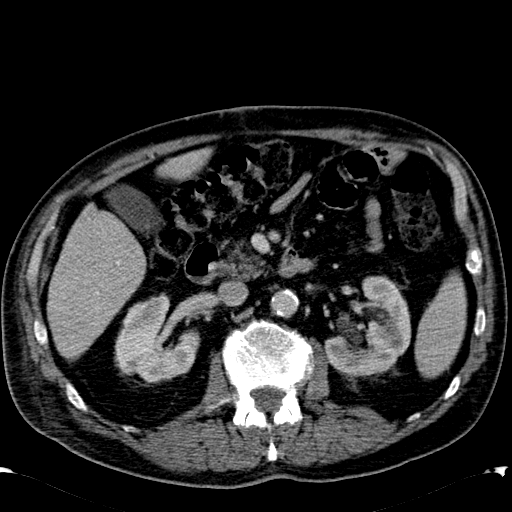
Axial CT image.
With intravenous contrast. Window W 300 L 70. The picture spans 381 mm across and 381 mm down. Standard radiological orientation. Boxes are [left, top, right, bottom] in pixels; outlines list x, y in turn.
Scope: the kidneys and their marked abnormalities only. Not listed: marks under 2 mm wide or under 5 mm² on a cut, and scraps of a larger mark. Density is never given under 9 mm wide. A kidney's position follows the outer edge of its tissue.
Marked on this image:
The right renal parenchyma is at [113, 292, 201, 385], cut through its middle third. The left renal parenchyma is at [322, 273, 414, 378], at the level of its middle third.
No focal abnormality is recorded in either kidney on this cut.